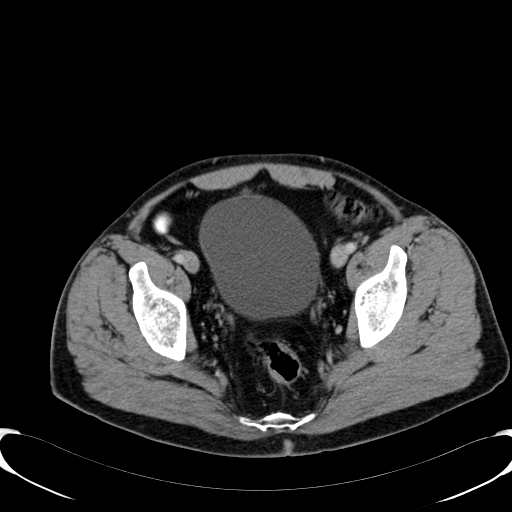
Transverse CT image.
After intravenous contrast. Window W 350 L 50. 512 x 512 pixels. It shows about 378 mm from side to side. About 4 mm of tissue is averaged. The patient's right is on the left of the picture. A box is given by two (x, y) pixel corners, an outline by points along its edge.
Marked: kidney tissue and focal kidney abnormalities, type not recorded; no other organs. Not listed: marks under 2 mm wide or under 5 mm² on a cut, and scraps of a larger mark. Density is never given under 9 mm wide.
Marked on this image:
No kidney is on this slice, which lies about 11 cm below the level of the kidney.